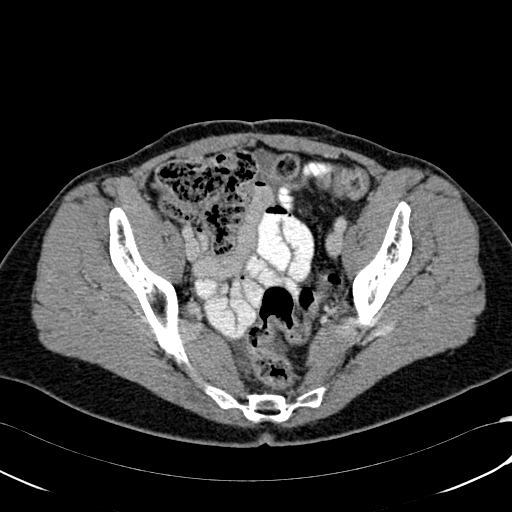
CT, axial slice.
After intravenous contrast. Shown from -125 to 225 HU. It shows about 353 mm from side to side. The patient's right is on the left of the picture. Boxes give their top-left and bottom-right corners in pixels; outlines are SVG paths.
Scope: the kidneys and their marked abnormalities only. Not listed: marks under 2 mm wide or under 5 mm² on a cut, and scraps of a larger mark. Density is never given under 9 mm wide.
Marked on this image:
This slice is about 11 cm below the level of the kidneys and shows no kidney.